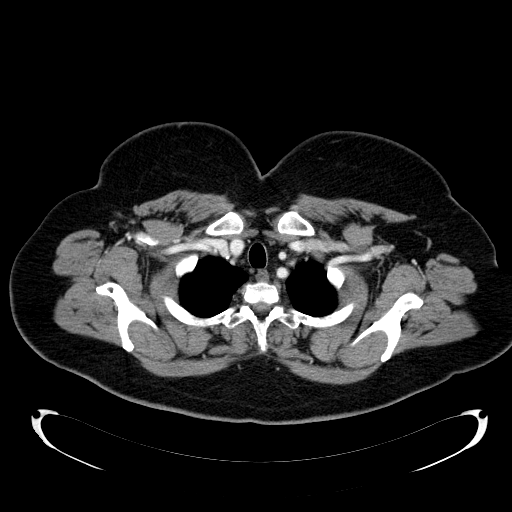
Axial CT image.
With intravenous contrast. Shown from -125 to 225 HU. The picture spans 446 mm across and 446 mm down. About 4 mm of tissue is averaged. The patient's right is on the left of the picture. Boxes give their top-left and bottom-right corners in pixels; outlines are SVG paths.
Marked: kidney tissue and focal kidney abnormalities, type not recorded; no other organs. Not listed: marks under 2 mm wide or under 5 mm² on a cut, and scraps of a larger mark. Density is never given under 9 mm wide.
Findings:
No kidney is on this slice, which lies roughly 24 cm above the level of the kidneys.